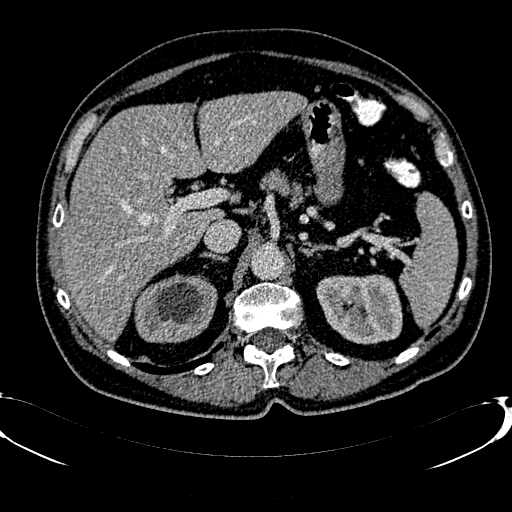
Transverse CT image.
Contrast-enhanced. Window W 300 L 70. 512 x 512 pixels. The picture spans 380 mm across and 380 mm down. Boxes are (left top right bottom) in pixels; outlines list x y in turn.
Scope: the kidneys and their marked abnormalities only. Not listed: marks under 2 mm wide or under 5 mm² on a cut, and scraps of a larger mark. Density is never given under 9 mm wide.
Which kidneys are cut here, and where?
Right kidney tissue: (133 275 219 345), cut through its upper pole. Left kidney (315 273 405 346), at the level of its upper pole.
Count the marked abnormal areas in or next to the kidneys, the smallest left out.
None.
No focal abnormality is marked in either kidney on this image.